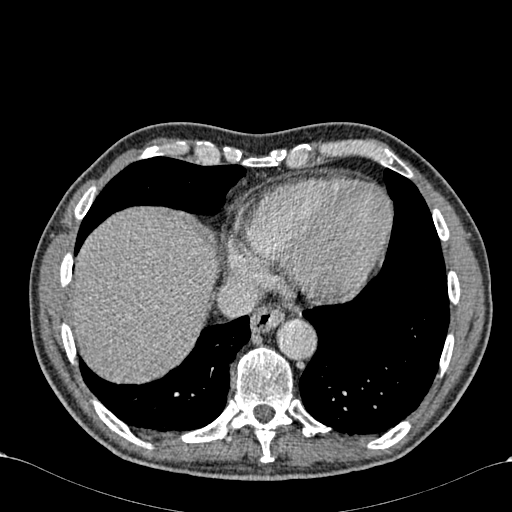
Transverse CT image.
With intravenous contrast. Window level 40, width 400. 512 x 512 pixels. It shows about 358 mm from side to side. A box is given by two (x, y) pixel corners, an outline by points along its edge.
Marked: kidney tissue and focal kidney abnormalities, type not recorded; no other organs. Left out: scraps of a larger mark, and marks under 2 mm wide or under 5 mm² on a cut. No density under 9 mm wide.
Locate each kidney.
This slice is roughly 6 cm above the level of the kidney and shows no kidney.
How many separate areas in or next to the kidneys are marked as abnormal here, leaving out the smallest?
None.